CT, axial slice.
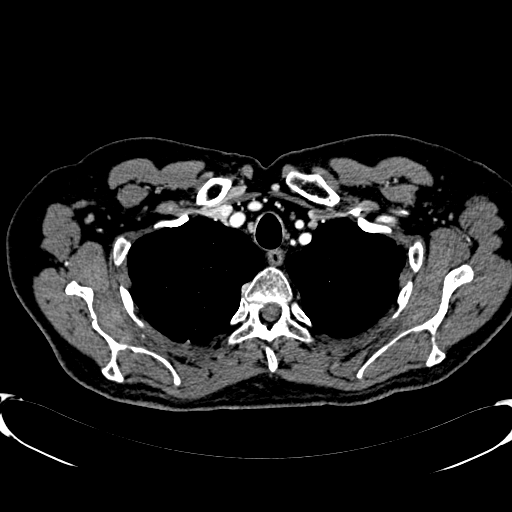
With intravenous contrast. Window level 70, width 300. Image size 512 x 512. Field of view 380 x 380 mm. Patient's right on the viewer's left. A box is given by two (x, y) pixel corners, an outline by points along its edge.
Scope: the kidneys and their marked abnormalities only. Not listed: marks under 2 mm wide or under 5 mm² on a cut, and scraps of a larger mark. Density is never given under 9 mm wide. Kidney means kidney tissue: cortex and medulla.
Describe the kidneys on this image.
This slice is about 27 cm above the level of the kidneys and shows no kidney.